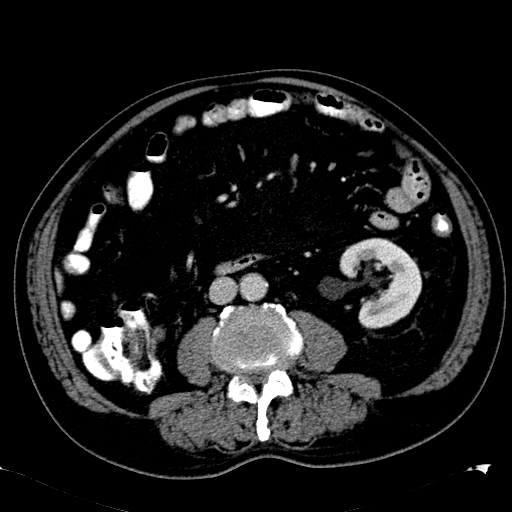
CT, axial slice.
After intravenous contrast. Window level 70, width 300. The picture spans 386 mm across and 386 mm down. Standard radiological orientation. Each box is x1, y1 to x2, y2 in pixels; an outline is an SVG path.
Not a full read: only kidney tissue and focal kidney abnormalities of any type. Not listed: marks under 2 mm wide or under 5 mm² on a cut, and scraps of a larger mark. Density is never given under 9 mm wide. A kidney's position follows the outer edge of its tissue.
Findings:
The right renal fossa holds no kidney. The left renal parenchyma is at x1=339 y1=237 x2=424 y2=330.
No focal abnormality is marked in the left kidney on this image.